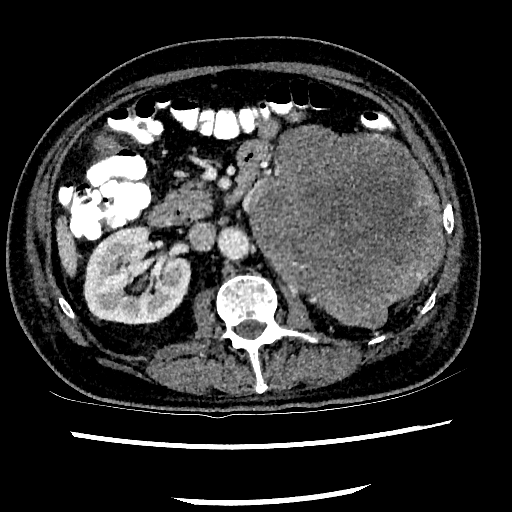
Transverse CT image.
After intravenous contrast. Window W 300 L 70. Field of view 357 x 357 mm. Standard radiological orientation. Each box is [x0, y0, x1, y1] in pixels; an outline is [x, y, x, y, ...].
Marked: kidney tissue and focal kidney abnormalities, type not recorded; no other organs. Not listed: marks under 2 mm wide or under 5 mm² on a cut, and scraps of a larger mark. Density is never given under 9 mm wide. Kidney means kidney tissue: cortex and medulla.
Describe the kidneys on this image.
The right renal parenchyma is at [83, 226, 193, 326]; the slice crosses its middle third. No left kidney tissue is outlined on this cut, only the abnormality.
| Finding and side | Description | Size on this cut | Attenuation | Position |
|---|---|---|---|---|
| abnormality, left kidney | - | 152 mm | mean about 50 HU | outline [307, 125, 320, 125, 327, 127, 333, 132, 333, 134, 336, 134, 338, 136, 379, 134, 394, 139, 401, 144, 414, 159, 417, 166, 424, 174, 436, 200, 438, 201, 440, 208, 440, 219, 440, 220, 442, 218, 442, 237, 445, 244, 444, 254, 442, 256, 442, 264, 438, 267, 438, 271, 436, 270, 428, 278, 417, 294, 405, 299, 397, 300, 387, 307, 386, 313, 388, 316, 384, 318, 387, 320, 384, 324, 385, 325, 381, 328, 372, 329, 357, 327, 356, 325, 347, 325, 324, 307, 307, 299, 309, 297, 308, 297, 298, 294, 279, 276, 260, 245, 253, 229, 250, 215, 251, 198, 265, 175, 276, 163, 277, 152, 282, 136, 290, 130] |
No focal abnormality is marked in the right kidney on this image.